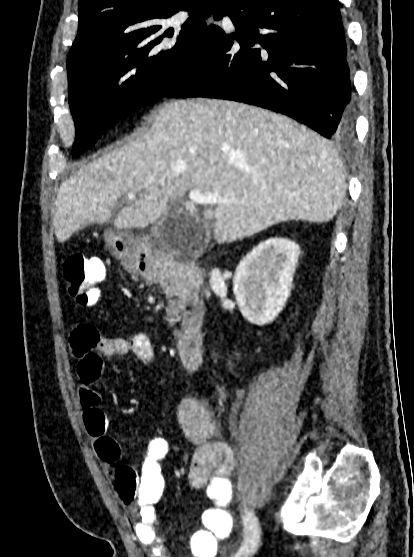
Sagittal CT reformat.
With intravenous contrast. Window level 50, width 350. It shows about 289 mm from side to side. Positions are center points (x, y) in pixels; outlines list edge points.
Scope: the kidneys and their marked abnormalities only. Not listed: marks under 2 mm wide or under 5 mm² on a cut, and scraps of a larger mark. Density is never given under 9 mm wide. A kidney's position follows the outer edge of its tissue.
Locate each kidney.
Right kidney tissue: outline (276, 234) (281, 234) (284, 237) (293, 240) (299, 246) (301, 254) (296, 265) (295, 275) (292, 281) (292, 290) (288, 301) (281, 312) (271, 323) (258, 326) (249, 323) (243, 317) (238, 306) (238, 302) (236, 300) (235, 292) (233, 290) (233, 282) (235, 279) (236, 270) (243, 258) (256, 246).
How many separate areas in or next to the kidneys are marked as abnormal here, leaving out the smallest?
None.
No focal lesion is recorded in the right kidney on this cut.